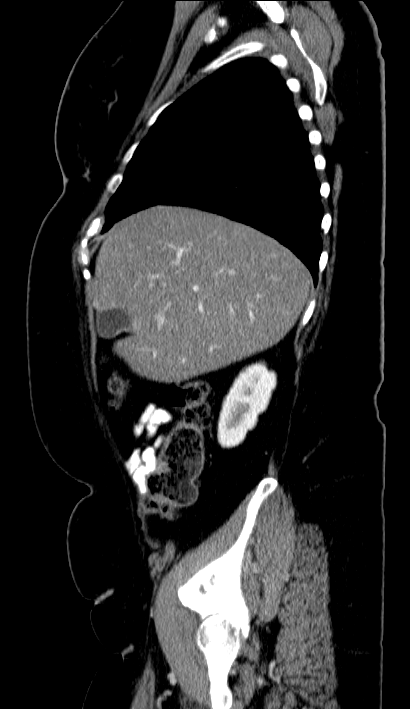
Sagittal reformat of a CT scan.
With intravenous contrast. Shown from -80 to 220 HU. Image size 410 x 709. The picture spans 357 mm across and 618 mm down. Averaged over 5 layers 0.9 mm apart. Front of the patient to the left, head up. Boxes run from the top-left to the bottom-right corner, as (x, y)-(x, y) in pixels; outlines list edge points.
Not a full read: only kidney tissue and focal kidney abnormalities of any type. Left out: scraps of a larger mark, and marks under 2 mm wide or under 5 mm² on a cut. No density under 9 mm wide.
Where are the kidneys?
Right kidney tissue: outline (255, 364) (264, 365) (270, 372) (272, 372) (275, 375) (275, 387) (271, 393) (271, 397) (268, 401) (266, 408) (259, 413) (255, 425) (251, 429) (247, 430) (248, 433) (239, 443) (227, 448) (222, 445) (219, 438) (219, 418) (224, 401) (227, 394) (234, 385) (237, 377) (248, 367).
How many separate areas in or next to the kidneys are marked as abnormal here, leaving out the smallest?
None to list on this cut.